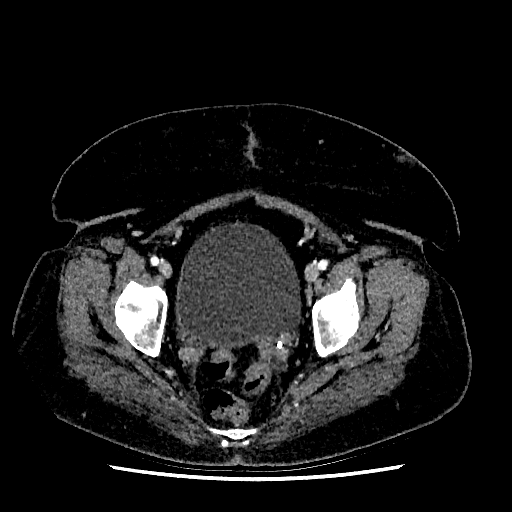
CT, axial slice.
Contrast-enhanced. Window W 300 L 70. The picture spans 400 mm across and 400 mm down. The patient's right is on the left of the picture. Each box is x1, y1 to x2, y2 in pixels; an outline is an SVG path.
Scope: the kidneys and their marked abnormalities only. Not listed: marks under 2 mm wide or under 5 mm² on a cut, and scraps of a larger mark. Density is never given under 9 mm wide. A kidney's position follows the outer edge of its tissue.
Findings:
This slice is roughly 12 cm below the level of the kidneys and shows no kidney.